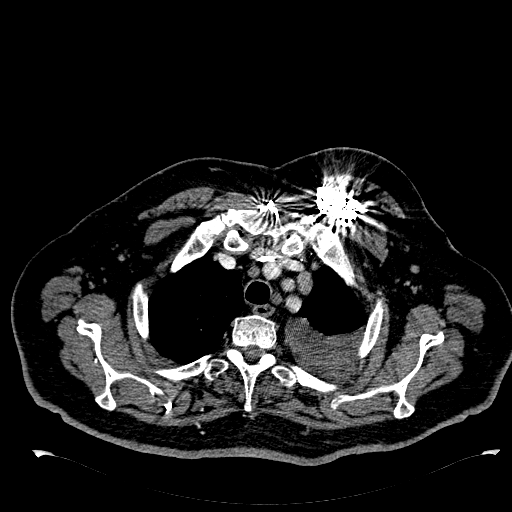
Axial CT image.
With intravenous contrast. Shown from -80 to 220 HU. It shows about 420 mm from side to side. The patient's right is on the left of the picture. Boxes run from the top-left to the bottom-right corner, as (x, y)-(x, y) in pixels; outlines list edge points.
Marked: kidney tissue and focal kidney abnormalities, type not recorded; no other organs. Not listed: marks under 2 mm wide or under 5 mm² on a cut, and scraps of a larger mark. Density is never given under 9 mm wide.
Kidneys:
No kidney is on this slice, which lies about 23 cm above the level of the kidneys.